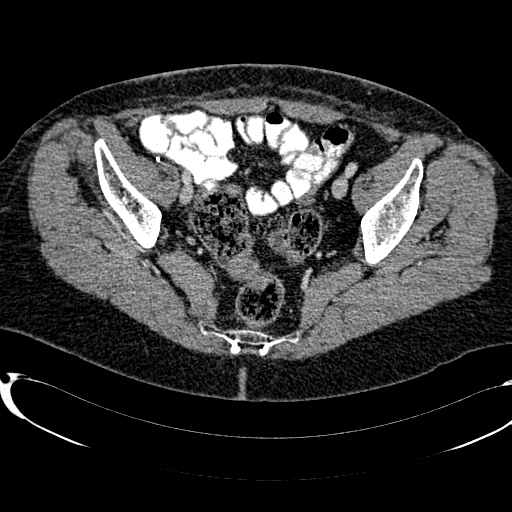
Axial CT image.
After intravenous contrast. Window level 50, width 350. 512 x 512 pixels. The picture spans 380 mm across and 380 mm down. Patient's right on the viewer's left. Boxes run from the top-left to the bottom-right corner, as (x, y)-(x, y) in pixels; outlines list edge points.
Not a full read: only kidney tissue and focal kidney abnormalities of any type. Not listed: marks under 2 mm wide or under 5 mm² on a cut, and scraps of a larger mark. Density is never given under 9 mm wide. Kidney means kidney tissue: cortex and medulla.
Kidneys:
This slice is about 9 cm below the level of the kidneys and shows no kidney.